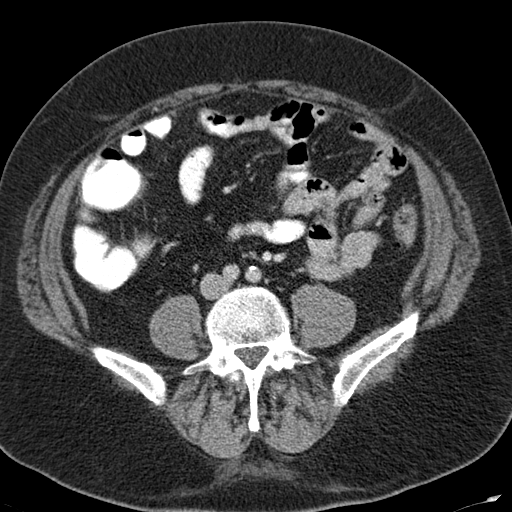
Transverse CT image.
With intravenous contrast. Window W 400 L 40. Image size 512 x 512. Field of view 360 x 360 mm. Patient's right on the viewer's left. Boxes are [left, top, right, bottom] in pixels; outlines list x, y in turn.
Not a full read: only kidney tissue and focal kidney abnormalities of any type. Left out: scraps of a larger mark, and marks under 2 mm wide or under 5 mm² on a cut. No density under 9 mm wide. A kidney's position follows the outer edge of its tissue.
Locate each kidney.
The slice lies below the level of the kidneys, by roughly 3 cm; no kidney tissue is cut.
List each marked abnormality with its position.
None.